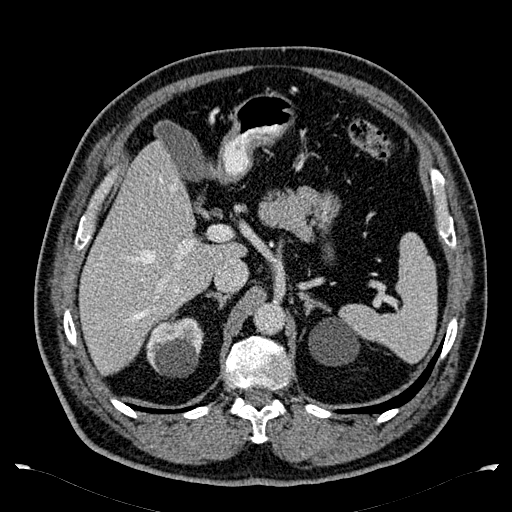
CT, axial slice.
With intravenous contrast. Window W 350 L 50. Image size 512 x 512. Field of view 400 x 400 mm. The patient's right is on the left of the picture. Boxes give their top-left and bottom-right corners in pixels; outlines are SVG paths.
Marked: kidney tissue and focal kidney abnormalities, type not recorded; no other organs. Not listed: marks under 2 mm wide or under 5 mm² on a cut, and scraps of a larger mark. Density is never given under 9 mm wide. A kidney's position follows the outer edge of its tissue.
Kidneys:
Right kidney tissue: outline M184 317H191L192 319L196 320L198 324L201 326L202 331L204 332V340L202 341V346L199 354L196 353L194 347L185 338H176L167 343H158L155 345L152 350V361L154 365L152 366L147 357V343L150 339L152 330L163 321L181 320Z; the slice crosses its upper third. No left kidney tissue is outlined on this cut, only the focal abnormality.
Focal abnormality of the right kidney, posterior part, 37 x 33 mm, at x1=151 y1=337 x2=198 y2=378; mean about 10 HU, darker than the nearby kidney tissue (about 115 HU).
40 x 38 mm focal abnormality of the left kidney, outline M331 317L344 320L358 339V349L354 359L350 363L340 366H327L318 362L313 358L309 350V335L312 329L319 322Z; attenuation near 5 HU, near water density.